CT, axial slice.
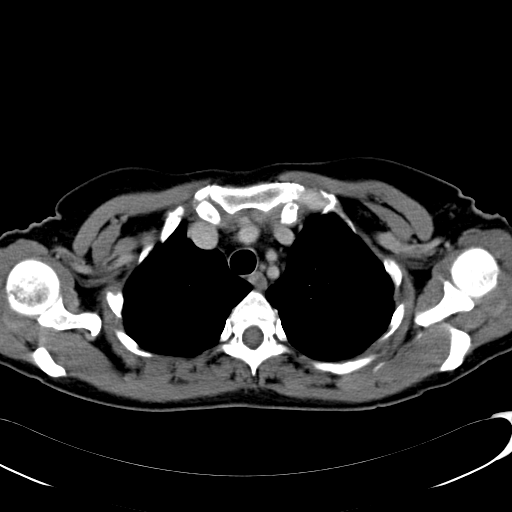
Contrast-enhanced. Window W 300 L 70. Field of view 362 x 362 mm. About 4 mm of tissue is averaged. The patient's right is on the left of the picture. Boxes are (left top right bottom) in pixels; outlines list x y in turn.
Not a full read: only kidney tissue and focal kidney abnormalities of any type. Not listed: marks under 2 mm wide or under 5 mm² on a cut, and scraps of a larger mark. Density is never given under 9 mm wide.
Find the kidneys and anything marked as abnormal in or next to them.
This slice is about 18 cm above the level of the kidneys and shows no kidney.